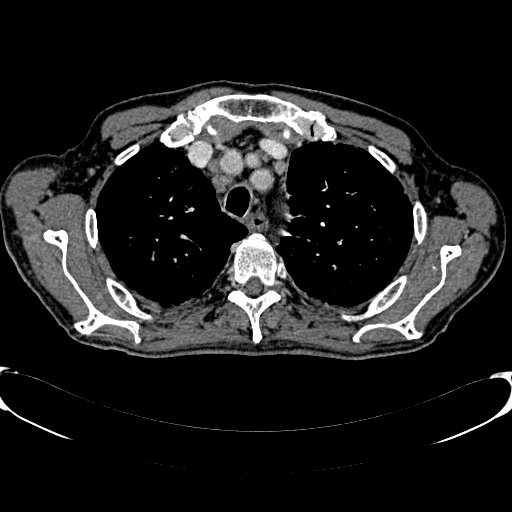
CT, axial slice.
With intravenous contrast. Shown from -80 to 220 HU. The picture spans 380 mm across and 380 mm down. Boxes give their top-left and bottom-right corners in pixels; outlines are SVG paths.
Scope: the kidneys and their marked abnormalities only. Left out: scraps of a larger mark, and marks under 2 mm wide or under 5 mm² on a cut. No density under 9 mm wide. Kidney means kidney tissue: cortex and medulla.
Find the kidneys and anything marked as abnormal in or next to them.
The slice lies above the level of the kidneys, by roughly 21 cm; no kidney tissue is cut.